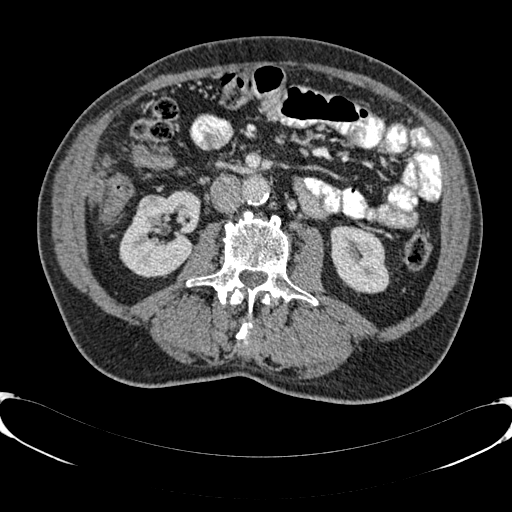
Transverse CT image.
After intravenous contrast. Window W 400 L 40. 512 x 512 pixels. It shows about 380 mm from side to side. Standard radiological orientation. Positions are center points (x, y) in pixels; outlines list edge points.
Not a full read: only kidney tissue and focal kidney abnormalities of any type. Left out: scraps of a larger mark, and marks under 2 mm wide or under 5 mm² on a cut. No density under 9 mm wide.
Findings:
Right kidney tissue: outline (174, 191) (185, 191) (195, 194) (200, 202) (200, 216) (198, 219) (198, 224) (196, 227) (184, 235) (192, 245) (192, 252) (181, 265) (165, 274) (159, 276) (141, 275) (132, 270) (125, 261) (123, 263) (123, 261) (121, 261) (120, 243) (127, 229) (134, 222) (140, 202) (144, 198) (150, 196) (151, 198) (148, 200) (148, 201) (151, 203) (155, 200) (155, 199) (153, 198) (154, 196) (161, 196) (166, 198) (170, 196) (170, 194). Left kidney tissue: outline (336, 226) (352, 226) (362, 231) (369, 232) (370, 234) (373, 234) (371, 236) (376, 238) (382, 245) (385, 251) (384, 263) (388, 273) (388, 283) (386, 287) (376, 292) (366, 293) (354, 290) (342, 278) (331, 260) (333, 252) (331, 233), cut through its lower pole.
[{"finding": "lesion", "kidney": "right", "notes": "only its edge is cut here", "location": "center (151, 200)"}]
The left kidney shows no marked lesion here.